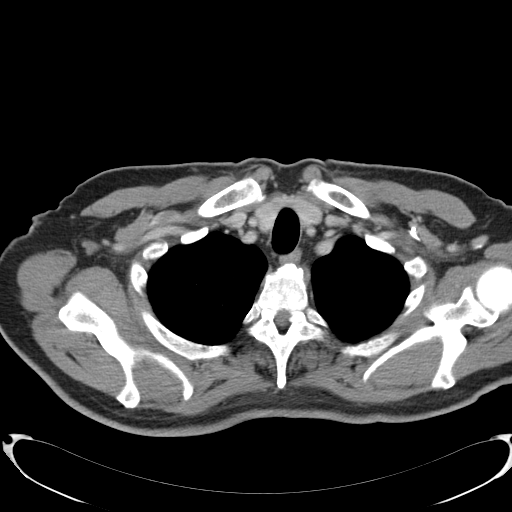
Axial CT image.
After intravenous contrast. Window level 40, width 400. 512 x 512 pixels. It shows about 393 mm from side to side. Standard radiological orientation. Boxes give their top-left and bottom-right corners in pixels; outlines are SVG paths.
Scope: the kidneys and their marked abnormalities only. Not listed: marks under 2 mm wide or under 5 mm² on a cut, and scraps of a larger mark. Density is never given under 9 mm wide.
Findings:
No kidney is on this slice, which lies roughly 27 cm above the level of the kidneys.